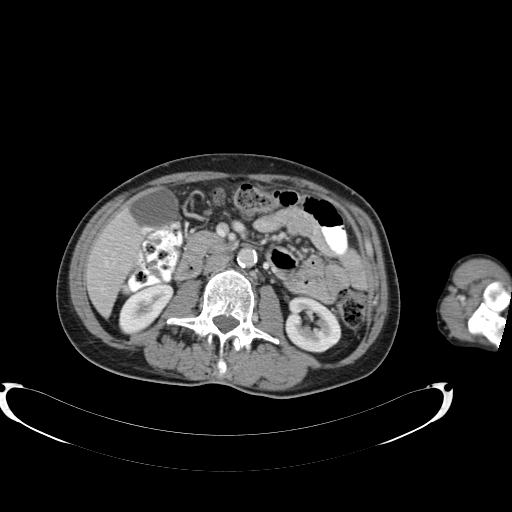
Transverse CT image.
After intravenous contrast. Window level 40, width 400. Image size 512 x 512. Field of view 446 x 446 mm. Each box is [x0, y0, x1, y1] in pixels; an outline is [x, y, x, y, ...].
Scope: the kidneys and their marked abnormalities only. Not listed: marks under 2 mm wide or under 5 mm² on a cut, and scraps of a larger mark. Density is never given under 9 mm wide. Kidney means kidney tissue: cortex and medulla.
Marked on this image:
Right kidney [117, 282, 175, 336], cut through its lower third. Left kidney tissue: [284, 295, 343, 354].
No focal abnormality is marked in either kidney on this image.